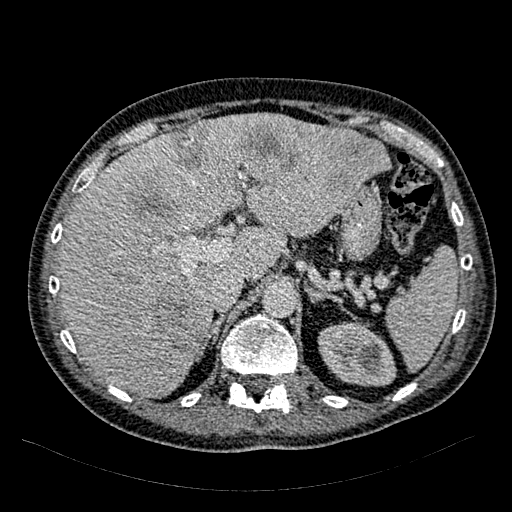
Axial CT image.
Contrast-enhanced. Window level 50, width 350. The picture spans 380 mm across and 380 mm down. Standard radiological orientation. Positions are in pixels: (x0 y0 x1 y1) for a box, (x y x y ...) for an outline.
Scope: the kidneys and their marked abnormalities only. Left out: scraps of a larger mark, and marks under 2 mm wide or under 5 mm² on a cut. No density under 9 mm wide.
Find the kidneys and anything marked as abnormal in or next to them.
No right kidney on this image. The left renal parenchyma is at (317 321 397 388), cut through its upper pole.
Focal abnormality of the left kidney, lateral part, 23 x 18 mm, at (356 343 383 374); average density 15 HU, hypodense to the adjacent parenchyma (90 HU).